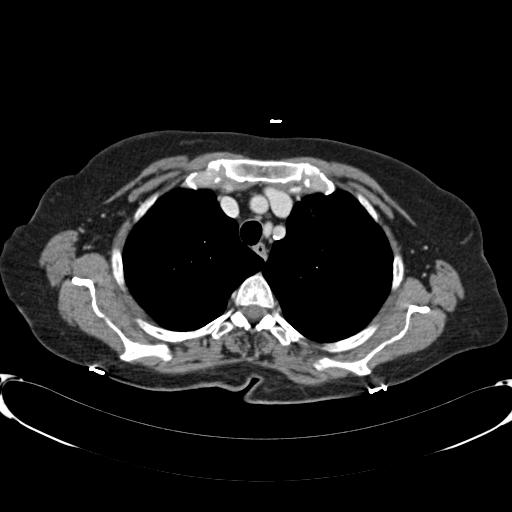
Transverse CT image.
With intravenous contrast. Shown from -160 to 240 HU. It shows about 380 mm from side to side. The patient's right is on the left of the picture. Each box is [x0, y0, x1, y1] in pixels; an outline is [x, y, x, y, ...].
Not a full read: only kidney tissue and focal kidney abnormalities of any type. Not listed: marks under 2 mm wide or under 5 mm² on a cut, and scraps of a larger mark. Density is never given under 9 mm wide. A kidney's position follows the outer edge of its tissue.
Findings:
The slice lies above the level of the kidney, by about 25 cm; no kidney tissue is cut.